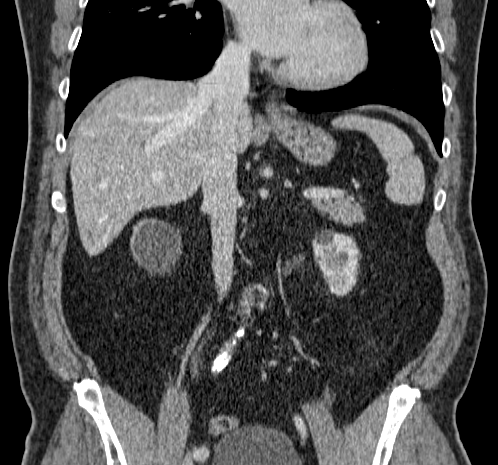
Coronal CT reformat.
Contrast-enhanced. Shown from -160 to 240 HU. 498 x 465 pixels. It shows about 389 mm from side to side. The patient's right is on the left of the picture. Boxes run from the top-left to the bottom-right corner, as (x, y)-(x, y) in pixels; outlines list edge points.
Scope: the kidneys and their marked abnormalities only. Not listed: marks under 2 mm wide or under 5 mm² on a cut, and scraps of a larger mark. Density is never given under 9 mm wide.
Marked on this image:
On the right, this cut meets only the lesion; it joins the kidney tissue on other slices. Left kidney tissue: outline (334, 232) (338, 234) (343, 234) (350, 238) (355, 243) (358, 250) (359, 273) (357, 284) (347, 296) (335, 296) (330, 292) (326, 284) (325, 278) (318, 264) (322, 261) (322, 259) (320, 256) (315, 257) (313, 250) (313, 242) (319, 245) (329, 245) (333, 243).
The right kidney has a lesion of 45 x 40 mm, outline (150, 221) (162, 221) (164, 223) (172, 225) (179, 231) (182, 242) (183, 251) (178, 258) (173, 271) (164, 276) (156, 276) (150, 274) (144, 267) (138, 263) (137, 256) (134, 251) (133, 238) (136, 233) (138, 225) (148, 223); attenuation near 5 HU. 16 x 13 mm lesion of the left kidney, medial part, at (314, 227)-(335, 247); attenuation near 10 HU, lower than the kidney tissue beside it (about 115 HU). 6 x 5 mm lesion of the left kidney, medial part, at (315, 254)-(323, 264). The left kidney has a lesion of 9 x 6 mm, at (337, 251)-(349, 262).